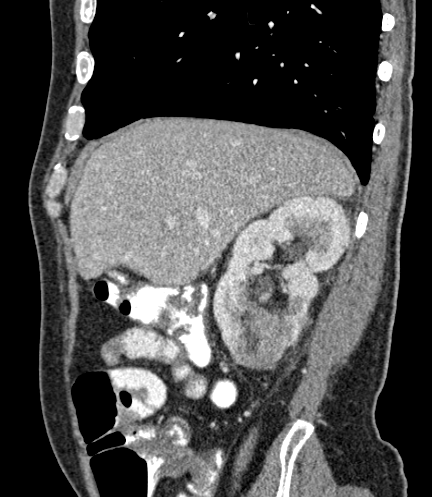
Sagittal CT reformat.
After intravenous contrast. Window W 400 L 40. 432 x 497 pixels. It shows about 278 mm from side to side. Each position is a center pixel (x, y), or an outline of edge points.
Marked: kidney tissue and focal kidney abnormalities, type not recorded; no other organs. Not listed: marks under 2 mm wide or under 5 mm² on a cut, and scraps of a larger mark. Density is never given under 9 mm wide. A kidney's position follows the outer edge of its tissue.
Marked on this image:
Right kidney tissue: outline (295, 197) (324, 197) (337, 204) (342, 209) (349, 220) (349, 243) (345, 248) (344, 253) (335, 262) (328, 268) (318, 272) (315, 275) (318, 280) (318, 293) (311, 303) (308, 314) (302, 322) (302, 331) (299, 334) (298, 340) (293, 337) (293, 332) (291, 330) (292, 325) (290, 323) (289, 317) (292, 315) (291, 314) (287, 314) (285, 317) (279, 317) (273, 316) (268, 312) (272, 310) (286, 310) (292, 303) (284, 275) (288, 264) (294, 263) (305, 253) (307, 240) (301, 237) (293, 238) (289, 241) (290, 244) (276, 248) (268, 256) (244, 264) (242, 266) (243, 269) (248, 272) (250, 278) (243, 285) (243, 292) (249, 298) (249, 302) (244, 303) (248, 308) (245, 309) (243, 312) (251, 316) (254, 316) (254, 320) (234, 322) (233, 323) (235, 324) (240, 326) (240, 335) (238, 337) (233, 337) (231, 340) (231, 345) (227, 346) (223, 340) (221, 327) (214, 316) (213, 299) (215, 297) (215, 292) (219, 286) (222, 276) (231, 264) (231, 256) (236, 245) (236, 242) (241, 234) (253, 222) (266, 219) (288, 200).
47 mm abnormality of the right kidney, outline (244, 302) (253, 302) (251, 305) (253, 307) (258, 308) (258, 315) (260, 313) (268, 313) (275, 316) (284, 317) (286, 314) (293, 314) (289, 318) (290, 322) (292, 324) (291, 329) (293, 331) (293, 336) (295, 341) (284, 350) (284, 353) (281, 357) (275, 362) (274, 369) (264, 370) (257, 368) (248, 368) (244, 365) (239, 365) (229, 350) (229, 345) (231, 344) (231, 338) (234, 336) (238, 336) (240, 333) (239, 326) (233, 322) (252, 320) (254, 318) (252, 316) (249, 315) (249, 313) (246, 310) (248, 307); average density 60 HU, hypodense to the adjacent parenchyma (115 HU).